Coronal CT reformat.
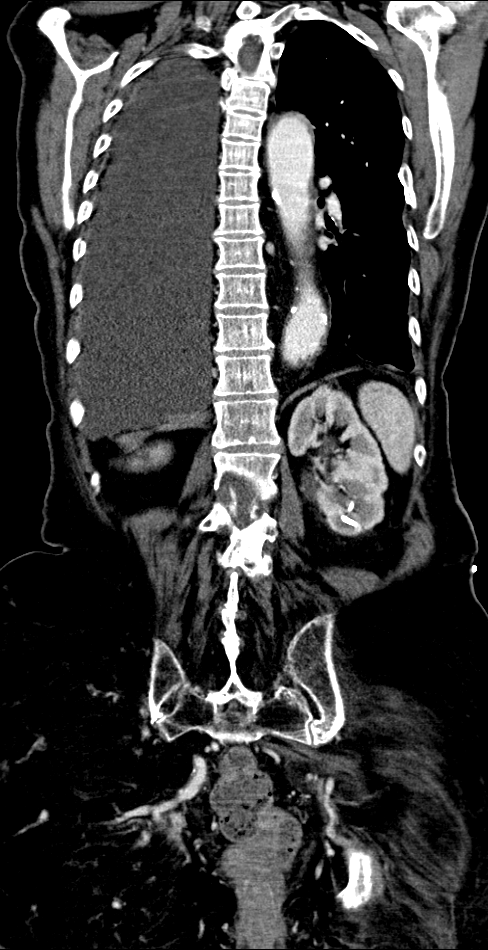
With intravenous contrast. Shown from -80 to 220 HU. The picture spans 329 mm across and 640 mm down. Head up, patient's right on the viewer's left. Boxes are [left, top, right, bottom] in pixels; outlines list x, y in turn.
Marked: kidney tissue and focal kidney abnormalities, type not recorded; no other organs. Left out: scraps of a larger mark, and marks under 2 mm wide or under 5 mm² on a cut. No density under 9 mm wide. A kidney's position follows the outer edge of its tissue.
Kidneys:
The right renal fossa holds no kidney. The left renal parenchyma is at [286, 384, 390, 537].
Left renal focal lesion, at [337, 403, 346, 412]; only its edge is cut here.